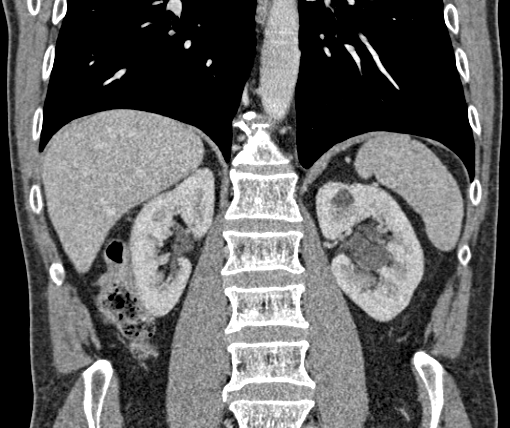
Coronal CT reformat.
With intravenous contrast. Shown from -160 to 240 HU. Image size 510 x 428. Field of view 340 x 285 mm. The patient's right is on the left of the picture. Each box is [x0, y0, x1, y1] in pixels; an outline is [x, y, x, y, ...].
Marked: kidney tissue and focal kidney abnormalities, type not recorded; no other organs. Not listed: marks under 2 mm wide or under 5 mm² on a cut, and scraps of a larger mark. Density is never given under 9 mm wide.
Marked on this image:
Right kidney tissue: outline [202, 168, 207, 168, 211, 171, 215, 182, 213, 217, 211, 219, 211, 223, 208, 230, 204, 236, 199, 239, 193, 237, 193, 234, 189, 230, 187, 222, 180, 214, 178, 214, 172, 218, 172, 226, 169, 231, 169, 234, 157, 249, 156, 257, 159, 261, 157, 270, 162, 276, 162, 281, 164, 282, 177, 268, 178, 259, 187, 259, 191, 264, 191, 273, 189, 275, 183, 292, 172, 310, 163, 317, 153, 317, 144, 310, 135, 296, 135, 275, 132, 271, 132, 259, 130, 257, 130, 235, 132, 233, 133, 223, 145, 203, 164, 192, 170, 191, 185, 178, 187, 178, 191, 174]. Left kidney tissue: outline [327, 182, 342, 182, 344, 184, 350, 185, 366, 184, 373, 185, 377, 188, 385, 190, 399, 205, 408, 218, 414, 230, 424, 255, 424, 273, 408, 305, 399, 314, 388, 321, 380, 321, 372, 317, 366, 313, 359, 305, 356, 304, 343, 292, 336, 275, 332, 271, 332, 262, 338, 255, 342, 253, 348, 253, 356, 245, 363, 244, 368, 241, 365, 237, 366, 230, 368, 228, 383, 227, 385, 226, 374, 218, 365, 217, 360, 219, 341, 237, 337, 239, 327, 238, 319, 225, 319, 221, 316, 215, 316, 197, 318, 191, 321, 186].
| Finding and side | Description | Size on this cut | Attenuation | Position |
|---|---|---|---|---|
| focal abnormality, left kidney | medial upper third | 1.3 x 1.2 cm | attenuation near 5 HU, close to water in density, darker than the nearby kidney tissue (about 120 HU) | [334, 188, 354, 208] |
| focal abnormality, left kidney | marked on only a few slices | - | - | point (371, 265) |
No focal abnormality is recorded in the right kidney on this cut.